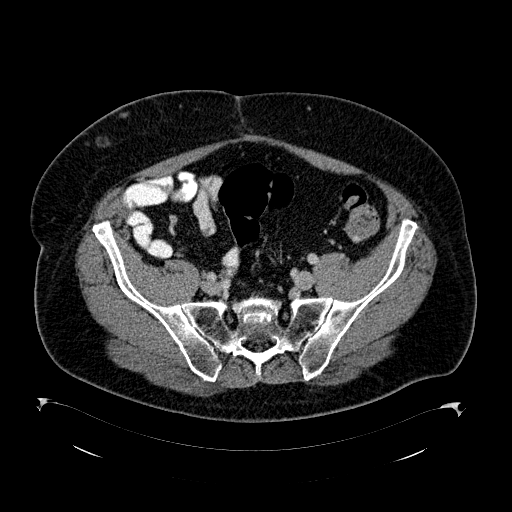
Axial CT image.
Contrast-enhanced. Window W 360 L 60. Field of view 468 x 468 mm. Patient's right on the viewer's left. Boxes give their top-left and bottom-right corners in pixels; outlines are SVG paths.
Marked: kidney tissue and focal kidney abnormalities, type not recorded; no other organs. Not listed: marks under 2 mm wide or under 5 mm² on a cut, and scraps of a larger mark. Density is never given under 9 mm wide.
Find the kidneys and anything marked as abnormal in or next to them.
The slice lies below the level of the kidneys, by roughly 12 cm; no kidney tissue is cut.